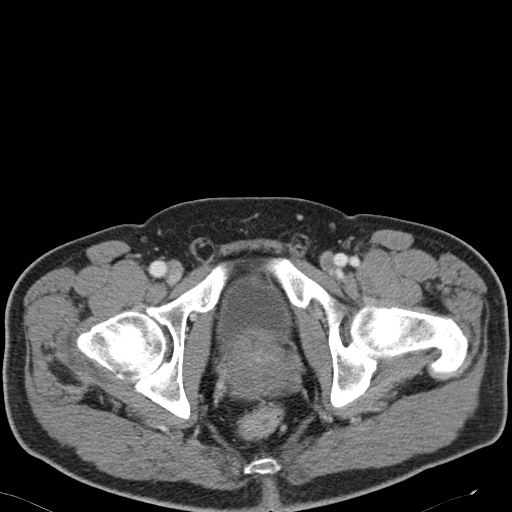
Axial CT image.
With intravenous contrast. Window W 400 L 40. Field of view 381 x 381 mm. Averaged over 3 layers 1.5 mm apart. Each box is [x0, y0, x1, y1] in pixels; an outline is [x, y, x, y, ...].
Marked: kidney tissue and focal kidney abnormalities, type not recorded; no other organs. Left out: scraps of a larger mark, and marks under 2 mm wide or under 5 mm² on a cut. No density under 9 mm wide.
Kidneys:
The slice lies below the level of the kidneys, by about 21 cm; no kidney tissue is cut.